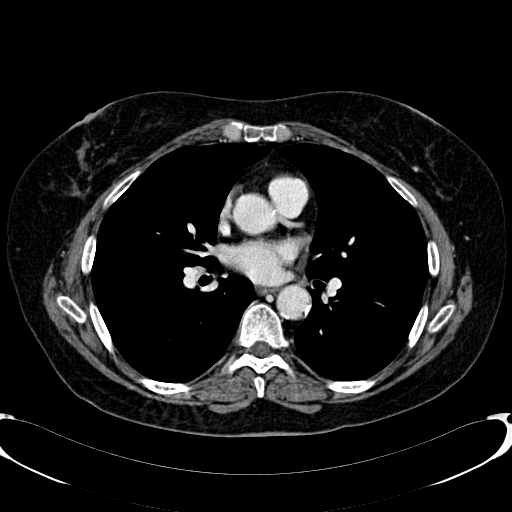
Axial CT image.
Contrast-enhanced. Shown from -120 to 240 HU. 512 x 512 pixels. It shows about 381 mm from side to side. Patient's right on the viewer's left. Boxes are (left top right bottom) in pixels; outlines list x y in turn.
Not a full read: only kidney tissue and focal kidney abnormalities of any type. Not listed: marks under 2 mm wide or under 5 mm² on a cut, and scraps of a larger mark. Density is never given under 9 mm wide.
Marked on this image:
This slice is roughly 12 cm above the level of the kidney and shows no kidney.